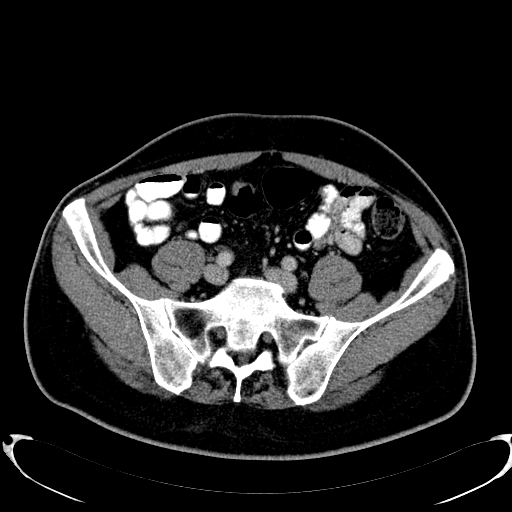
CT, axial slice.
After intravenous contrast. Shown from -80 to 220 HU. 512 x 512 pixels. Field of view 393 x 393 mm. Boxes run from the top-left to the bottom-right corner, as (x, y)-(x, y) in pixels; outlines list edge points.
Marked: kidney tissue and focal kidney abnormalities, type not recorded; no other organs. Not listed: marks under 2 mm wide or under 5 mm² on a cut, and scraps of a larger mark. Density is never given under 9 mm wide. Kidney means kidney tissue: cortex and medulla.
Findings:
No kidney is on this slice, which lies about 7 cm below the level of the kidneys.